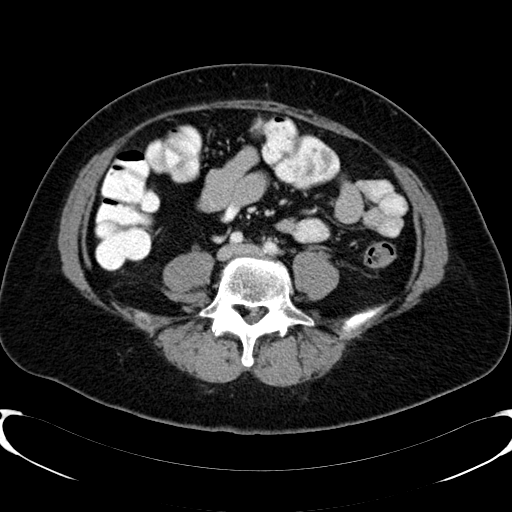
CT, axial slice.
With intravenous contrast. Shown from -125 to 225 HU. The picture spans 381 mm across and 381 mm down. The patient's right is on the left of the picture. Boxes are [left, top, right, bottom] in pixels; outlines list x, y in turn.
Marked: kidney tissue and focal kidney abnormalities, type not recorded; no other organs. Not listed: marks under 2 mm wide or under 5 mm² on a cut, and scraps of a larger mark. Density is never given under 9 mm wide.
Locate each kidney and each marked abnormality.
The slice lies below the level of the kidneys, by roughly 3 cm; no kidney tissue is cut.